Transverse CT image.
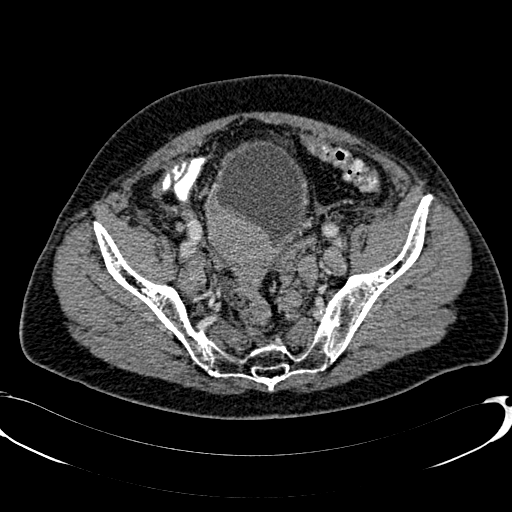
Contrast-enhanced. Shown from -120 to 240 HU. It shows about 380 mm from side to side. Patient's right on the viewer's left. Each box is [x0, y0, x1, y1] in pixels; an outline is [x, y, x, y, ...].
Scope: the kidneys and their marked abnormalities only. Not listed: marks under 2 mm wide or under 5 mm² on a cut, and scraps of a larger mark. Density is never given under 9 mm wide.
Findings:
This slice is about 11 cm below the level of the kidneys and shows no kidney.